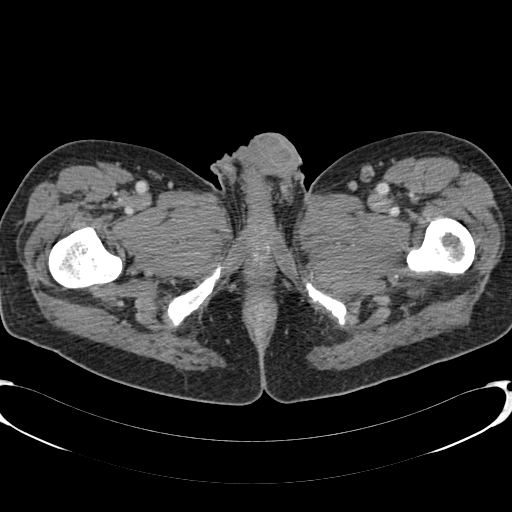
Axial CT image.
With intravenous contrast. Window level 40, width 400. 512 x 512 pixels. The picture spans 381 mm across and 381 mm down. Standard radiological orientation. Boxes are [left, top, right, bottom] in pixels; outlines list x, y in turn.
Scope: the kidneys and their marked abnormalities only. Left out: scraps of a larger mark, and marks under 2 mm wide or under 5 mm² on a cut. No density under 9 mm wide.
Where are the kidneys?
No kidney is on this slice, which lies about 26 cm below the level of the kidneys.
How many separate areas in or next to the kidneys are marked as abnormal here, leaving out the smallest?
None.